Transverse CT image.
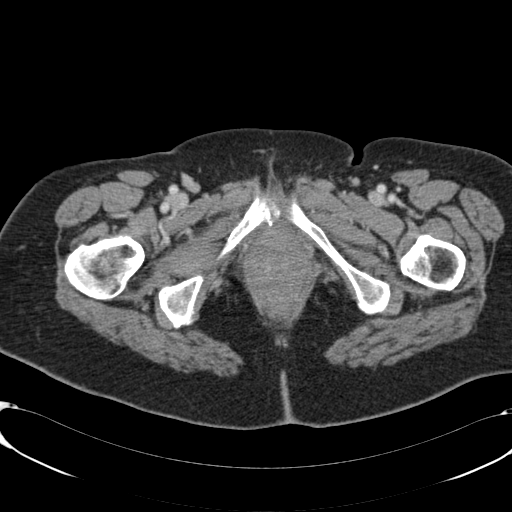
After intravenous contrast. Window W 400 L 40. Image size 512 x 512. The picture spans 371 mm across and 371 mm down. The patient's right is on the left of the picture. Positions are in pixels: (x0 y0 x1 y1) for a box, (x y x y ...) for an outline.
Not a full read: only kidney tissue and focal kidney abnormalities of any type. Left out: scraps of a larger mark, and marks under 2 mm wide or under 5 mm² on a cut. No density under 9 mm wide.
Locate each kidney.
The slice lies below the level of the kidneys, by roughly 21 cm; no kidney tissue is cut.
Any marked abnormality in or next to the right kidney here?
No.
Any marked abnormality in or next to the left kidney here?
No.